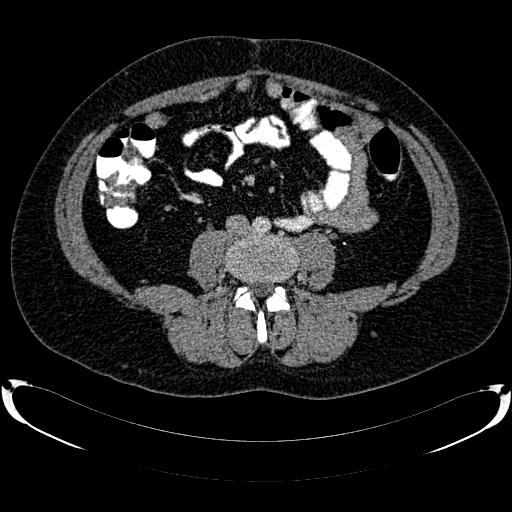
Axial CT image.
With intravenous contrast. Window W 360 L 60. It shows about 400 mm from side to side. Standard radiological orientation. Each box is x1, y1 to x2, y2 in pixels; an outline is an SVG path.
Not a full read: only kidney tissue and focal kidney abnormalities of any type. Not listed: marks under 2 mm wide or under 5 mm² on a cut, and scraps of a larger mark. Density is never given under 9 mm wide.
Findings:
No kidney is on this slice, which lies less than 3 cm below the level of the kidneys.